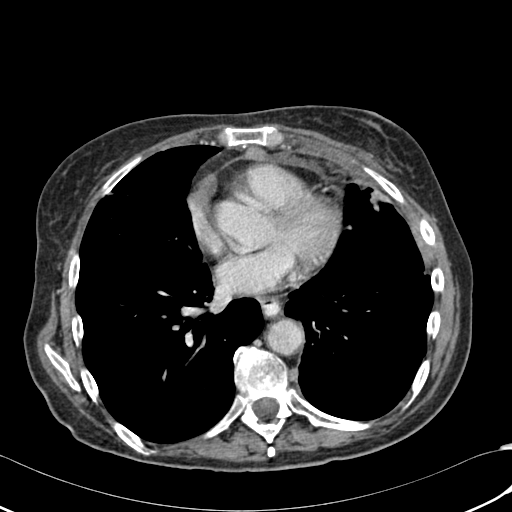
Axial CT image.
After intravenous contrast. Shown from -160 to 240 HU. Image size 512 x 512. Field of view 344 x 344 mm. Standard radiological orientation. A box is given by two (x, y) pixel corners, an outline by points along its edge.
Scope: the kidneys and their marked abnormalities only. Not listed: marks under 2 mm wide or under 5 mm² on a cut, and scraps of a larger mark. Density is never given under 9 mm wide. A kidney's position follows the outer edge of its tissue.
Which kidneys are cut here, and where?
No kidney is on this slice, which lies about 9 cm above the level of the kidneys.
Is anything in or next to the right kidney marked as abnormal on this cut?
No.
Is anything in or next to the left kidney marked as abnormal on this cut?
No.